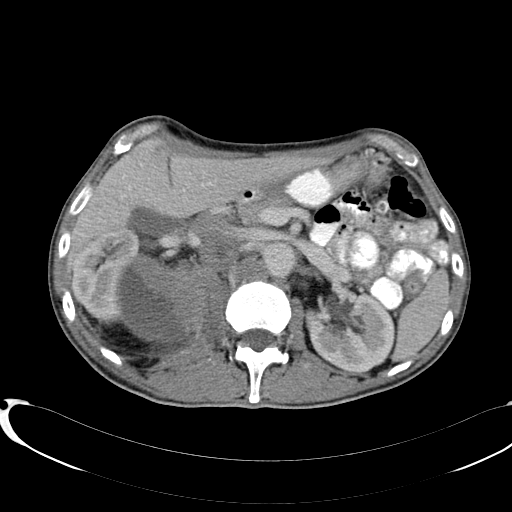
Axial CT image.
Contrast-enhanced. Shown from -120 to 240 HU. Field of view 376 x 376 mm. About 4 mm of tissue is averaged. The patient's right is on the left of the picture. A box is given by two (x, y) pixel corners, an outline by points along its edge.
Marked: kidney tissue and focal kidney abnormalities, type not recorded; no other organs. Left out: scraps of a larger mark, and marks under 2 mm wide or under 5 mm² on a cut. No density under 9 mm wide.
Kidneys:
Right kidney tissue: outline (117, 227) (125, 227) (126, 229) (132, 230) (138, 236) (139, 253) (138, 257) (128, 268) (120, 282) (120, 317) (116, 321) (105, 321) (91, 315) (89, 310) (83, 304) (83, 302) (79, 300) (72, 291) (72, 270) (75, 259) (80, 252) (82, 252) (87, 246) (90, 245) (91, 242) (96, 240) (103, 233) (115, 230). Left kidney tissue: outline (362, 294) (368, 294) (370, 297) (373, 297) (371, 299) (380, 304) (385, 311) (391, 316) (392, 322) (394, 323) (394, 342) (392, 343) (392, 349) (389, 352) (388, 357) (385, 359) (383, 364) (375, 366) (368, 372) (346, 372) (345, 370) (332, 365) (330, 362) (325, 361) (316, 353) (315, 348) (312, 345) (312, 341) (310, 340) (308, 326) (306, 325) (306, 315) (308, 314) (308, 310) (315, 310) (317, 313) (319, 313) (319, 318) (325, 323) (328, 323) (331, 329) (341, 338) (346, 335) (348, 329) (354, 332) (360, 332) (364, 327) (364, 324) (353, 313) (353, 308) (355, 299), cut through its mid portion.
No focal abnormality is marked in either kidney on this image.